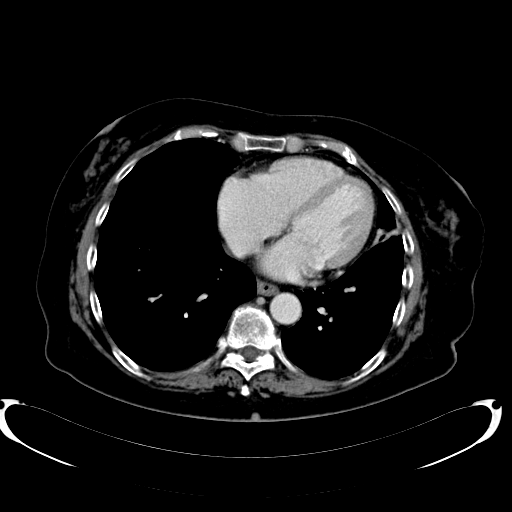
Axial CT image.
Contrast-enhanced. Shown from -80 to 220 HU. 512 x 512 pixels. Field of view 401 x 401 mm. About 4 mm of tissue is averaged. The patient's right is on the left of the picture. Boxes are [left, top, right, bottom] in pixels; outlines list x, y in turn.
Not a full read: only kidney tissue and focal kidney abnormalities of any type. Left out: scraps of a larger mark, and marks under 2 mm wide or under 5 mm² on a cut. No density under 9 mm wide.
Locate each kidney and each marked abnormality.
No kidney is on this slice, which lies roughly 7 cm above the level of the kidneys.